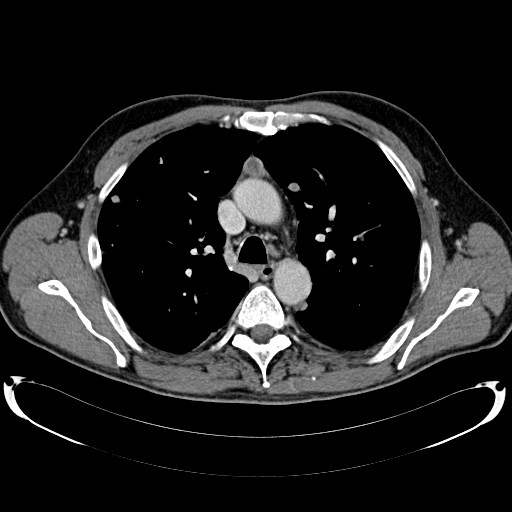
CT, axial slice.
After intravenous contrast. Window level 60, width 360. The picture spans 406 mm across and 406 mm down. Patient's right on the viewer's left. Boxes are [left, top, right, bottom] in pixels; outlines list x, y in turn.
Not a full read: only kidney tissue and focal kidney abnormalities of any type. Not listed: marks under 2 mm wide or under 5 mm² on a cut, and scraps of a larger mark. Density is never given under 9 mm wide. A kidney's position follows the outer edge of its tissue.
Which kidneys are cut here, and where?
This slice is roughly 20 cm above the level of the kidneys and shows no kidney.
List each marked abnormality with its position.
None.